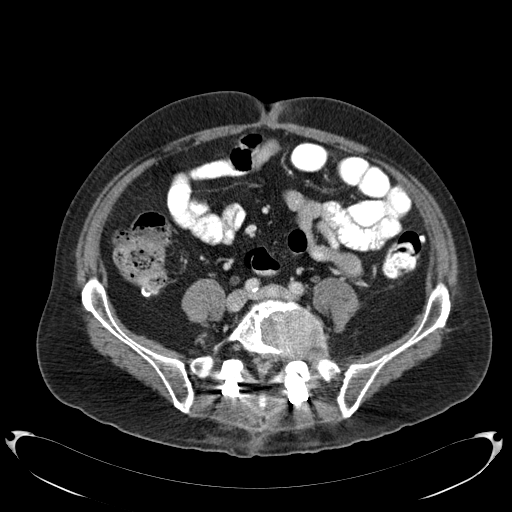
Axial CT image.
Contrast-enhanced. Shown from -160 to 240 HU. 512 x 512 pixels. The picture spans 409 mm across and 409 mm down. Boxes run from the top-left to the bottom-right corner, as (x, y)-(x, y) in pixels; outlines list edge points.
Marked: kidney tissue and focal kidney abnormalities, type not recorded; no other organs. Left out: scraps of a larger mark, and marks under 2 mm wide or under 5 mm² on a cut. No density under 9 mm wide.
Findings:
The slice lies below the level of the kidneys, by about 5 cm; no kidney tissue is cut.